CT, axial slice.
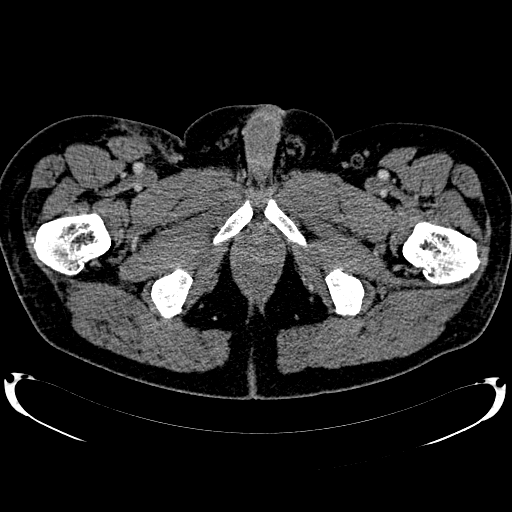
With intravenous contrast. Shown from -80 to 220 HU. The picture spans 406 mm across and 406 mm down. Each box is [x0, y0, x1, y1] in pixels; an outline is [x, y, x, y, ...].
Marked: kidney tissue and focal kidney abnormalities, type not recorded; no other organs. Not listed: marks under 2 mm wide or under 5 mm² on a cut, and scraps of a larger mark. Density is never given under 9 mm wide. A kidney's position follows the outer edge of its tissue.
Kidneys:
No kidney is on this slice, which lies roughly 23 cm below the level of the kidneys.